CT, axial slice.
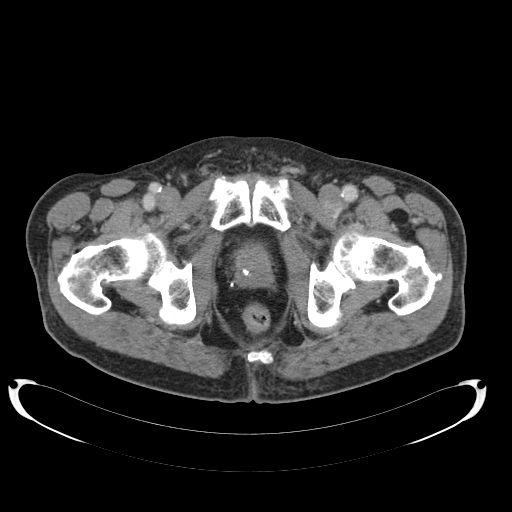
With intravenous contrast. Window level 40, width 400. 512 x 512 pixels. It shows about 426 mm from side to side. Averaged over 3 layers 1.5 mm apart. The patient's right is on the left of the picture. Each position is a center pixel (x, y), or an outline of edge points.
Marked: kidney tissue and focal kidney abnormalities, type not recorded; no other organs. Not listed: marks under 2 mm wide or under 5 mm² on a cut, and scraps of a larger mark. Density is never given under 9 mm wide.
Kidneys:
The slice lies below the level of the kidneys, by roughly 18 cm; no kidney tissue is cut.